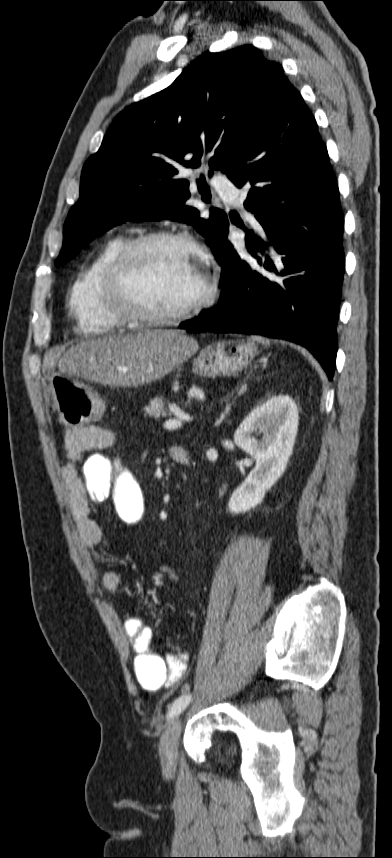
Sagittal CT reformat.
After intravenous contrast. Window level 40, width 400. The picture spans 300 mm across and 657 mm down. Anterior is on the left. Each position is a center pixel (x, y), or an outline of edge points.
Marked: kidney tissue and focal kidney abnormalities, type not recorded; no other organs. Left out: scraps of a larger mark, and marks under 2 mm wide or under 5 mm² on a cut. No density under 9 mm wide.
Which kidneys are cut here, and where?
Left kidney tissue: outline (275, 394) (288, 394) (295, 402) (297, 406) (297, 412) (299, 414) (296, 437) (293, 442) (291, 456) (282, 475) (257, 505) (250, 508) (248, 511) (231, 511) (229, 507) (229, 500) (233, 492) (252, 471) (256, 464) (253, 458) (249, 456) (235, 443) (236, 430) (245, 417) (256, 406).
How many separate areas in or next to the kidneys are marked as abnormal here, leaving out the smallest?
None.
No focal abnormality is marked in the left kidney on this image.